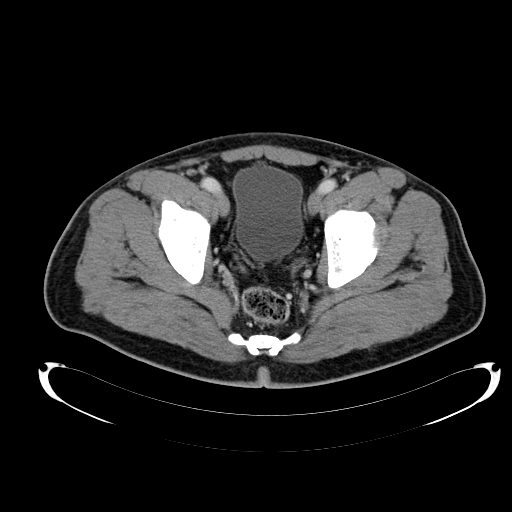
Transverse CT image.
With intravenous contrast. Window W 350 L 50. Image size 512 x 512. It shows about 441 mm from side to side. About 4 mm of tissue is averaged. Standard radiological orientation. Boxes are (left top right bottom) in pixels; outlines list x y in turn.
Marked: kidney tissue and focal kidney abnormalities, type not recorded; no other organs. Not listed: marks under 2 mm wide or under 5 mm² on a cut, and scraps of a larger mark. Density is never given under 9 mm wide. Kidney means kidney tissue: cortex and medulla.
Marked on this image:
The slice lies below the level of the kidneys, by about 14 cm; no kidney tissue is cut.